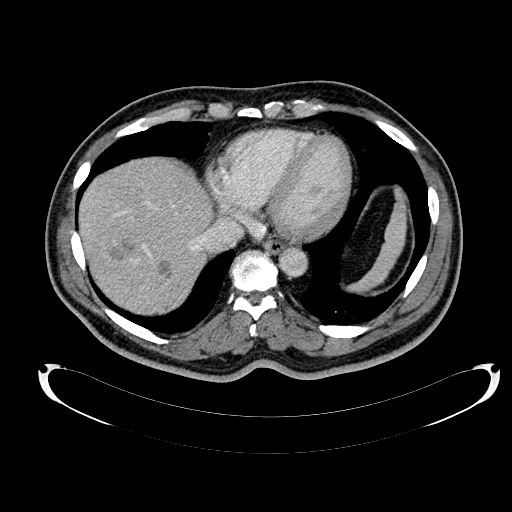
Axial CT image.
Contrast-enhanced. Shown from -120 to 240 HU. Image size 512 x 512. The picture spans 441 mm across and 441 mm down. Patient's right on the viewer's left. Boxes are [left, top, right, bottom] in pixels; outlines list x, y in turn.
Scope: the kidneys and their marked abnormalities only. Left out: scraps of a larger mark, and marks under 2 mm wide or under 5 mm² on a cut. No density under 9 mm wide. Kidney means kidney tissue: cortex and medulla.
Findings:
This slice is about 6 cm above the level of the kidneys and shows no kidney.